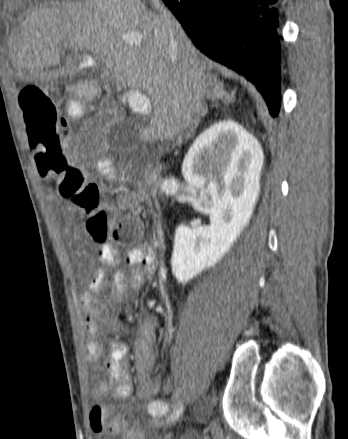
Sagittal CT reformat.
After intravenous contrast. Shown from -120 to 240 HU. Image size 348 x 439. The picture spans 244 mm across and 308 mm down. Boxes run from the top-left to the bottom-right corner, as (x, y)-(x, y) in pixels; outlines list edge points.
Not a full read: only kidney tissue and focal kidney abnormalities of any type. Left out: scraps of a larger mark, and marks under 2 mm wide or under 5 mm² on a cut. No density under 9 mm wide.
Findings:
The right renal parenchyma is at (170, 116)-(266, 284).
The right kidney shows no marked focal abnormality here.